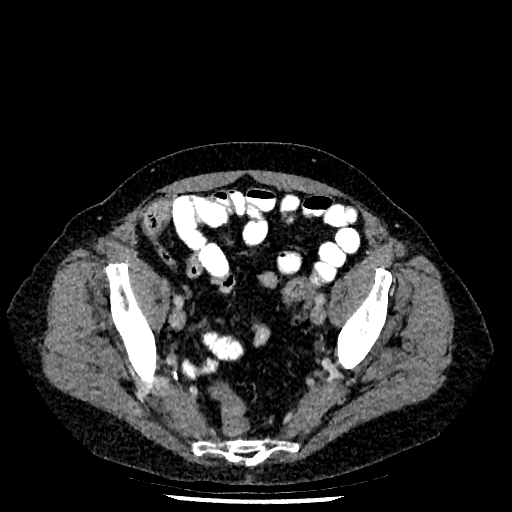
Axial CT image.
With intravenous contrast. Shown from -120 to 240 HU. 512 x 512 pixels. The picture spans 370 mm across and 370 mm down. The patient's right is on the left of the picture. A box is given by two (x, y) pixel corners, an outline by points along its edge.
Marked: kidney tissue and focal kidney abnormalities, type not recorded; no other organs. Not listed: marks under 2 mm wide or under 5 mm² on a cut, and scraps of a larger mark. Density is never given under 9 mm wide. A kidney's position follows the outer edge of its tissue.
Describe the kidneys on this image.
No kidney is on this slice, which lies about 9 cm below the level of the kidneys.